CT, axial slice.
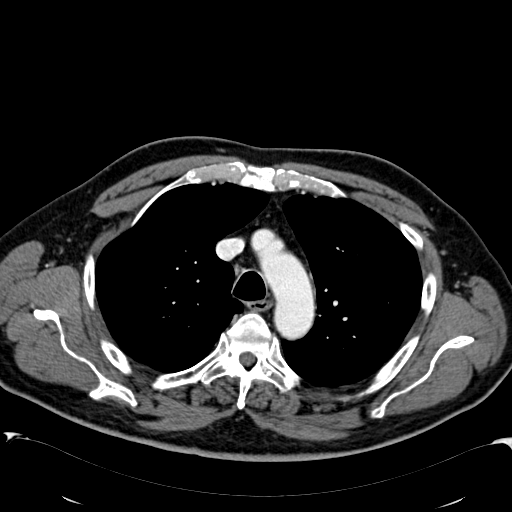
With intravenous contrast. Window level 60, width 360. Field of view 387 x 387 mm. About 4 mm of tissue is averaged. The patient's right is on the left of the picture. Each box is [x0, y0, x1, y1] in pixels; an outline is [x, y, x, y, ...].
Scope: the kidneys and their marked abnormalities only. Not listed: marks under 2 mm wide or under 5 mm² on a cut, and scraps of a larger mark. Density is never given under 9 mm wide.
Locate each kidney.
No kidney is on this slice, which lies about 19 cm above the level of the kidneys.
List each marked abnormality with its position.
None.